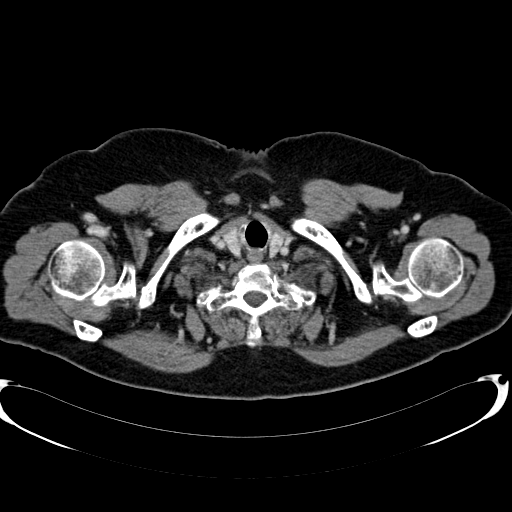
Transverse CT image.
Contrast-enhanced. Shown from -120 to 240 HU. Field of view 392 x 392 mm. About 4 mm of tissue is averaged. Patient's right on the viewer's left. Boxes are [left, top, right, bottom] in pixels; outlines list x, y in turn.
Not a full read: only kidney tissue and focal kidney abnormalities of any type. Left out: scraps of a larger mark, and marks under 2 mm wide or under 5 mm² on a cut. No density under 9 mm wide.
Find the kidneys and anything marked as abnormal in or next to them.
No kidney is on this slice, which lies roughly 23 cm above the level of the kidneys.